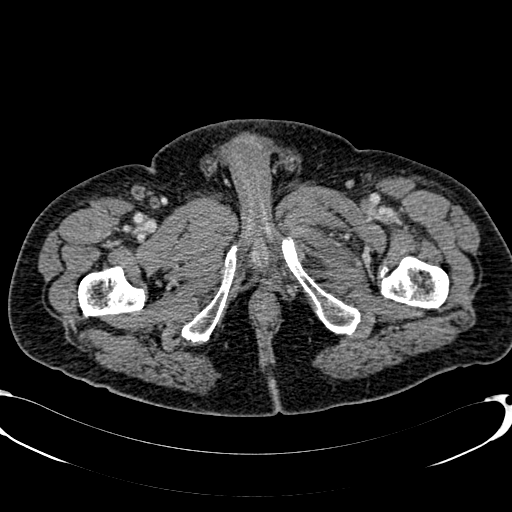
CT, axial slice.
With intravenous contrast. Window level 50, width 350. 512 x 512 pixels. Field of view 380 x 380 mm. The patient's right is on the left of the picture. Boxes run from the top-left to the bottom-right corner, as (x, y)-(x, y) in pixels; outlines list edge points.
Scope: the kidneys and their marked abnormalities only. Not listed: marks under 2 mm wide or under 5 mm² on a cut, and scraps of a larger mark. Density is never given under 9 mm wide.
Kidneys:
The slice lies below the level of the kidneys, by roughly 23 cm; no kidney tissue is cut.